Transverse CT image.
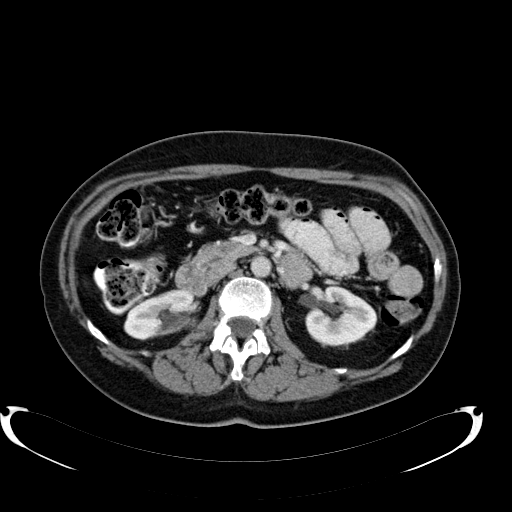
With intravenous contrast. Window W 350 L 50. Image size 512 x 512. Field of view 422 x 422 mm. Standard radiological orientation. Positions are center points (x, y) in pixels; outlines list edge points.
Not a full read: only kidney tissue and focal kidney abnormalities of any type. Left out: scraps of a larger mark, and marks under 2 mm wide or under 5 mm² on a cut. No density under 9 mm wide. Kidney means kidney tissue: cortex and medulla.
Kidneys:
Right kidney tissue: outline (172, 290) (183, 290) (186, 291) (190, 296) (193, 296) (193, 301) (188, 309) (185, 309) (182, 312) (171, 312) (168, 309) (167, 309) (166, 311) (162, 312) (158, 317) (163, 323) (163, 326) (161, 327) (161, 330) (158, 335) (153, 337) (152, 339) (142, 341) (127, 334) (125, 330) (125, 323) (127, 317) (129, 316) (133, 308) (140, 305) (142, 302) (149, 300) (150, 298) (162, 295) (165, 292); the slice crosses its lower pole. Left kidney tissue: outline (330, 286) (339, 286) (352, 292) (354, 295) (362, 298) (374, 309) (376, 313) (376, 324) (374, 329) (372, 329) (363, 339) (357, 342) (349, 343) (348, 345) (330, 346) (323, 345) (322, 343) (314, 340) (309, 334) (306, 325) (306, 317) (308, 313) (310, 313) (314, 309) (317, 309) (318, 311) (322, 311) (332, 319) (336, 319) (339, 318) (347, 308) (344, 305) (342, 305) (339, 302) (326, 301) (325, 291); the slice crosses its interpolar region.
No lesion is recorded in either kidney on this cut.